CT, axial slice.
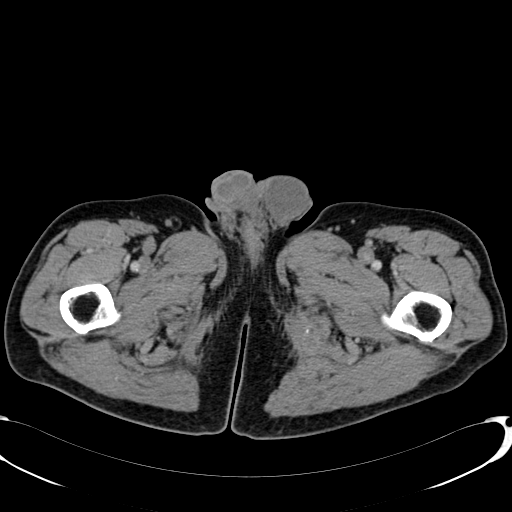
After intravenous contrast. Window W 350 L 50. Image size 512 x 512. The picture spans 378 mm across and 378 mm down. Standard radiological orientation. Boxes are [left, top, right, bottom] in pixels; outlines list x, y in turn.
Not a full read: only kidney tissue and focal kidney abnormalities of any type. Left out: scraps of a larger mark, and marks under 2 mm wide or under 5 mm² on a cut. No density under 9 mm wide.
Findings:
This slice is about 22 cm below the level of the kidneys and shows no kidney.